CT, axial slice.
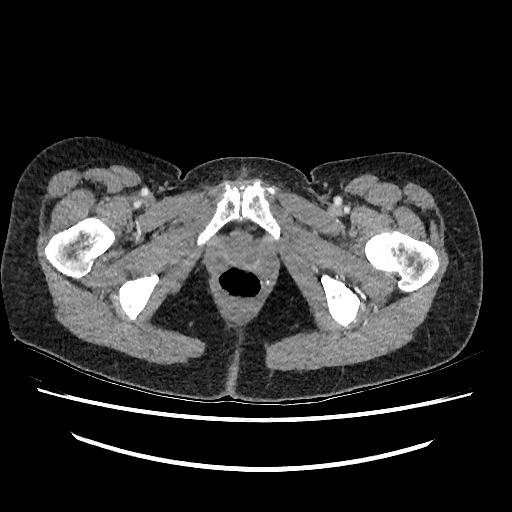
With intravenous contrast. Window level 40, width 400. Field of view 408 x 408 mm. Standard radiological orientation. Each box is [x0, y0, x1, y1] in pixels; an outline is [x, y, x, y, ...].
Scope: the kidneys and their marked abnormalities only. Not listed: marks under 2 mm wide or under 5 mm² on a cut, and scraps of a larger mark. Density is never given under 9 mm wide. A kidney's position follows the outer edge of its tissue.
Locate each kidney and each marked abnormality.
The slice lies below the level of the kidneys, by about 22 cm; no kidney tissue is cut.